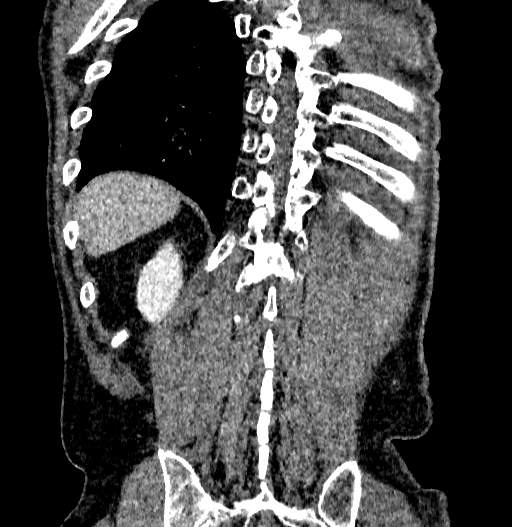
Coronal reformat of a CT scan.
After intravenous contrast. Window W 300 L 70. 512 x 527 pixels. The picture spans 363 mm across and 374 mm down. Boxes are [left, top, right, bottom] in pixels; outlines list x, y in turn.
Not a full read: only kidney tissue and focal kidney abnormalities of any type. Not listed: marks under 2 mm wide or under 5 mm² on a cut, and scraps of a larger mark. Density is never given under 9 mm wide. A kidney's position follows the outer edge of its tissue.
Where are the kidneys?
The right renal parenchyma is at [136, 243, 183, 321]. The left kidney is not seen on this cut.
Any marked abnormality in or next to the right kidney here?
No. No focal abnormality is marked in the right kidney on this image.
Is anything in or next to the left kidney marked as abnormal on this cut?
No.